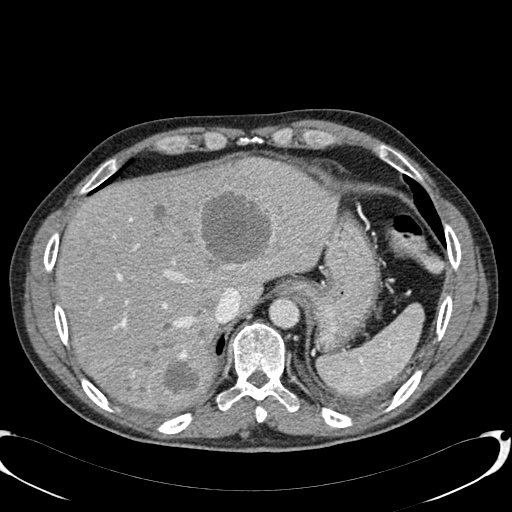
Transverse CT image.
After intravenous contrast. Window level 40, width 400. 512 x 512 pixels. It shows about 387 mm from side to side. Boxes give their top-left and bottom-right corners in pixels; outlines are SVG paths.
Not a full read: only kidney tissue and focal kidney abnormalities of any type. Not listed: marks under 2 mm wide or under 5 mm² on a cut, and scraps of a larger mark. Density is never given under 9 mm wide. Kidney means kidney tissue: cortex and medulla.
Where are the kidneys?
The slice lies above the level of the kidney, by roughly 3 cm; no kidney tissue is cut.
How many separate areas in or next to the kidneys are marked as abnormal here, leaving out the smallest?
None.